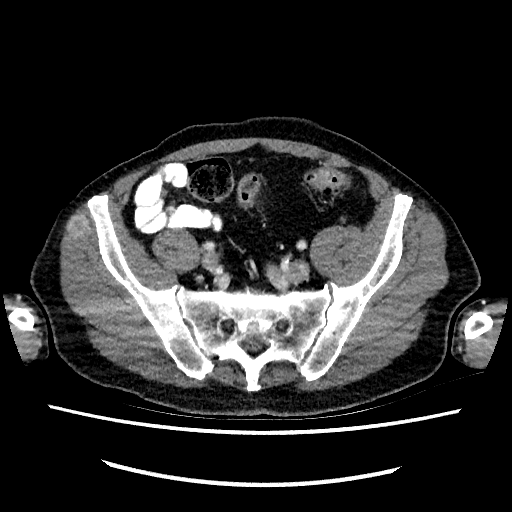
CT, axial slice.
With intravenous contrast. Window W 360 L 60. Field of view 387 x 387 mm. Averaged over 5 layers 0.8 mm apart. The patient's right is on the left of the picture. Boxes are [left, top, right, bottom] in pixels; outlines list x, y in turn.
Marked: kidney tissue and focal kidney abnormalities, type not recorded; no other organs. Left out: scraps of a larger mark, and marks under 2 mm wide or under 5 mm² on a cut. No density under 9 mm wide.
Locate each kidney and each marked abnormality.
No kidney is on this slice, which lies about 10 cm below the level of the kidney.